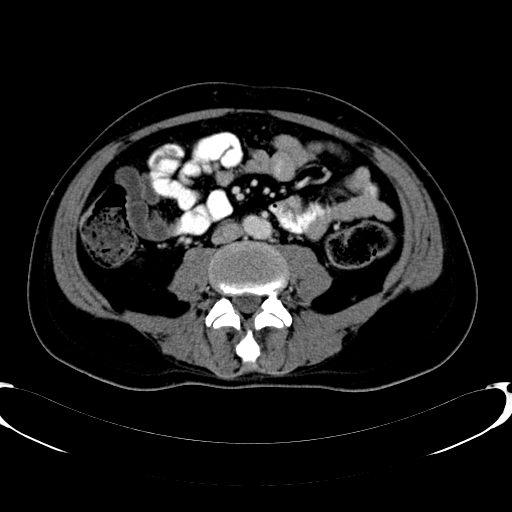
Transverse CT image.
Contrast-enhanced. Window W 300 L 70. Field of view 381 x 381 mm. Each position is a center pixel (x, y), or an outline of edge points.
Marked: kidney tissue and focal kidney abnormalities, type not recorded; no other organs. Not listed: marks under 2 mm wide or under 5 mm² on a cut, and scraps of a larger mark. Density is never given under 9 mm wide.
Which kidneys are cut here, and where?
The slice lies below the level of the kidneys, by less than 3 cm; no kidney tissue is cut.
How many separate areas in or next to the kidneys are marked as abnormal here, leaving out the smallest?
None.